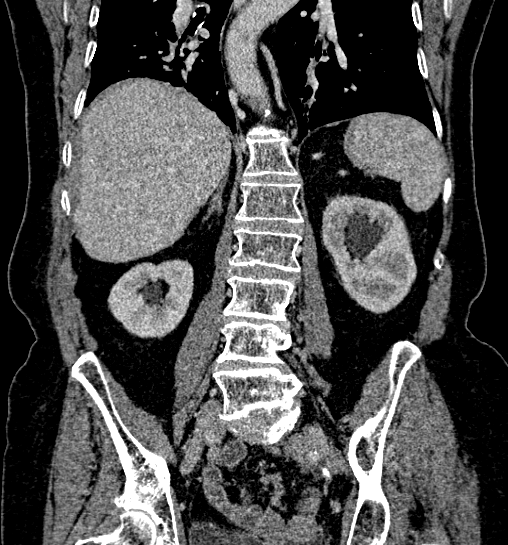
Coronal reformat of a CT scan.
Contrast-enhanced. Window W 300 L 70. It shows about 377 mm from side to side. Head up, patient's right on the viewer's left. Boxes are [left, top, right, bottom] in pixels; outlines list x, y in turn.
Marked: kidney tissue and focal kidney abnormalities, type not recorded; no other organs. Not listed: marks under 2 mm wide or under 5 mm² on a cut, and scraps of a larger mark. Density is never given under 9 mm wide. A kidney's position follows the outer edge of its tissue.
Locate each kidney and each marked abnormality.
Right kidney tissue: outline [171, 260, 188, 262, 191, 265, 194, 273, 194, 286, 192, 296, 188, 299, 188, 308, 183, 320, 173, 330, 158, 338, 143, 338, 131, 334, 118, 321, 108, 308, 108, 295, 111, 292, 114, 284, 128, 270, 139, 263, 151, 262, 157, 266, 162, 262, 167, 262]. Left kidney tissue: outline [344, 196, 359, 196, 379, 201, 398, 212, 407, 227, 414, 255, 414, 261, 417, 268, 417, 276, 411, 290, 391, 310, 382, 313, 373, 312, 361, 306, 355, 301, 346, 290, 343, 284, 342, 275, 338, 270, 335, 258, 325, 247, 323, 241, 323, 214, 335, 200].
No focal abnormality is marked in either kidney on this image.